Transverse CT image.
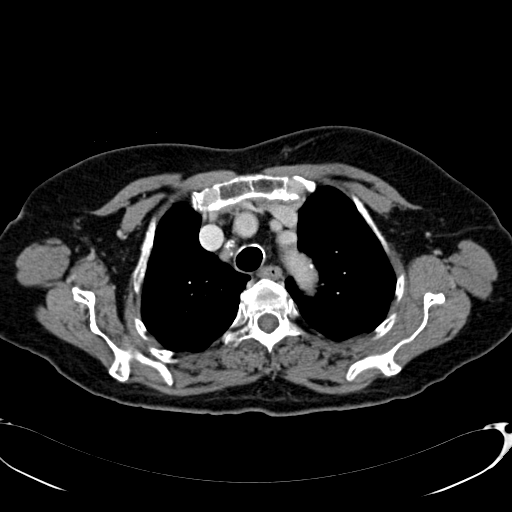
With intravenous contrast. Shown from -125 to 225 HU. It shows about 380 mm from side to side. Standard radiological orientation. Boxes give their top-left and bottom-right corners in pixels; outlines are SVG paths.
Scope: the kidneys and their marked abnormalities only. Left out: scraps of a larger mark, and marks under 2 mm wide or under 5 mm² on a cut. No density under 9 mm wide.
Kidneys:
This slice is roughly 22 cm above the level of the kidneys and shows no kidney.